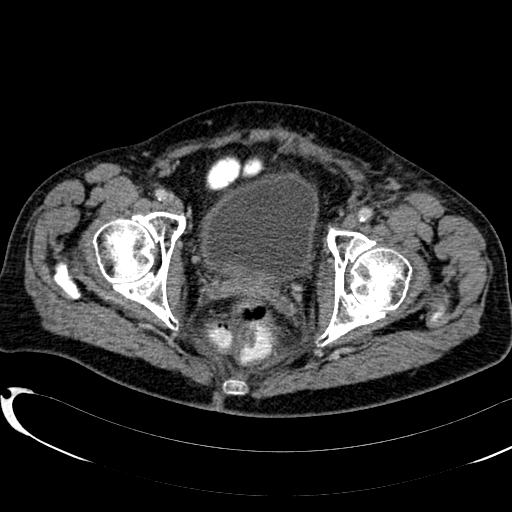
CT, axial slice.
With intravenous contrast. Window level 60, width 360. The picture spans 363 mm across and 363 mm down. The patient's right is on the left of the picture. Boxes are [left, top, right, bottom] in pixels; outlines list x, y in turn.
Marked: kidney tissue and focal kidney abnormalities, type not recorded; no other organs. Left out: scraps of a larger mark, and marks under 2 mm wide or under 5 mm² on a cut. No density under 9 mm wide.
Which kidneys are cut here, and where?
The slice lies below the level of the kidneys, by about 12 cm; no kidney tissue is cut.
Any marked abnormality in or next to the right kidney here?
No.
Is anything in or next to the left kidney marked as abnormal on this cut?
No.